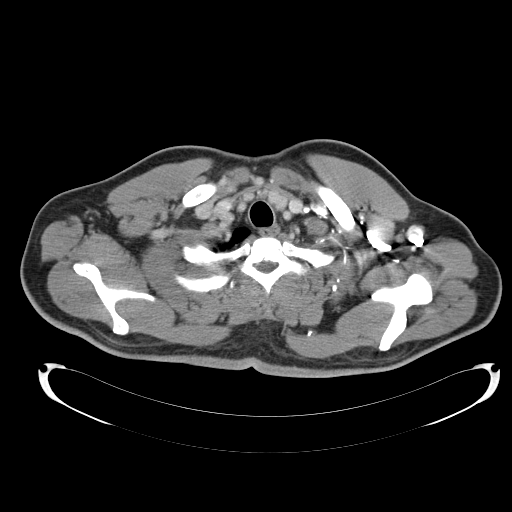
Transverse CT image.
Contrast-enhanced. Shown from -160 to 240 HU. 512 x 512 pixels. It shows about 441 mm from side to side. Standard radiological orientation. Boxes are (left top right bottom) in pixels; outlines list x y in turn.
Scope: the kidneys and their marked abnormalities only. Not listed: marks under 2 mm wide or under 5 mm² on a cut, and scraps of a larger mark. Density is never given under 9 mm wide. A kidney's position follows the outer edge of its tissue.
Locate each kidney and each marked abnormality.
This slice is roughly 24 cm above the level of the kidneys and shows no kidney.